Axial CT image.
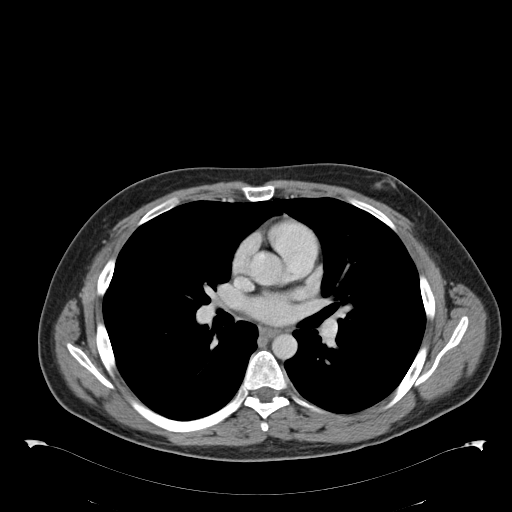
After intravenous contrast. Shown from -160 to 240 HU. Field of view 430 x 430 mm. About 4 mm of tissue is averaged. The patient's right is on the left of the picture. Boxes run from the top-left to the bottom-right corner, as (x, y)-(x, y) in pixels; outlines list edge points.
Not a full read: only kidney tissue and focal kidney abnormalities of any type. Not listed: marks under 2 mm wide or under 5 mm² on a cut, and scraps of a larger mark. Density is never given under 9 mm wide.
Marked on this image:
No kidney is on this slice, which lies about 15 cm above the level of the kidneys.